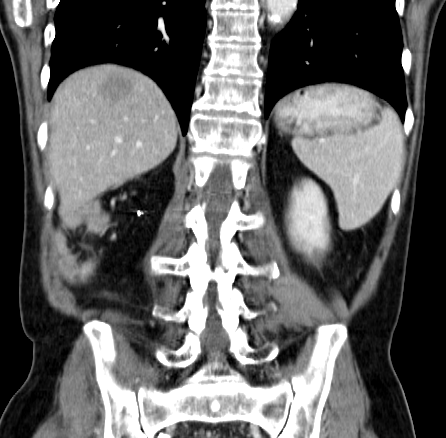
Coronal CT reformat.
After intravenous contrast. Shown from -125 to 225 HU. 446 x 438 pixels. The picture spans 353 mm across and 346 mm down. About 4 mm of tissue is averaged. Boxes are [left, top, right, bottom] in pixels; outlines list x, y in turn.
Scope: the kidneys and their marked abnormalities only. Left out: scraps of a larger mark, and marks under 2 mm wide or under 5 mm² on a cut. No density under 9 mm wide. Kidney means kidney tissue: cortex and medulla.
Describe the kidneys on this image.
No right kidney on this image. Left kidney [284, 178, 333, 264].
No focal abnormality is marked in the left kidney on this image.